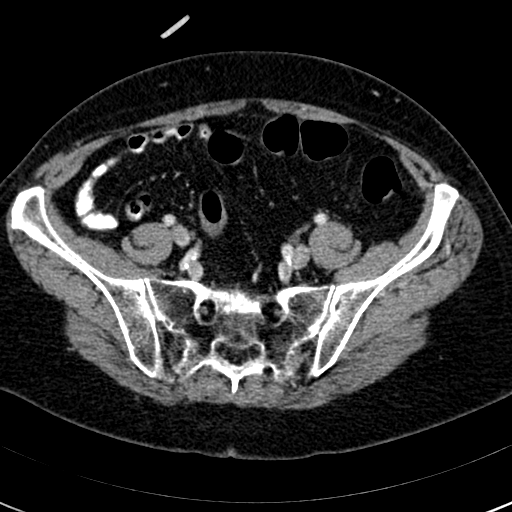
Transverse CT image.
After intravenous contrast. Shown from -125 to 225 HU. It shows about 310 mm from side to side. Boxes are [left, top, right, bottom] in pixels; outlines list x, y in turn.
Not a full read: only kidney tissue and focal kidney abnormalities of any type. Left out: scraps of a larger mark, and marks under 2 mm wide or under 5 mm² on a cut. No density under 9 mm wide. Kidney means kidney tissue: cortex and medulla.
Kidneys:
The slice lies below the level of the kidneys, by roughly 11 cm; no kidney tissue is cut.